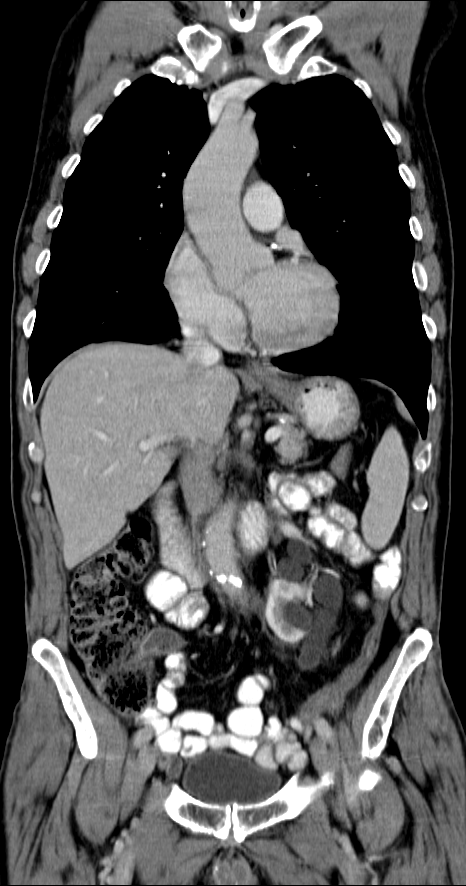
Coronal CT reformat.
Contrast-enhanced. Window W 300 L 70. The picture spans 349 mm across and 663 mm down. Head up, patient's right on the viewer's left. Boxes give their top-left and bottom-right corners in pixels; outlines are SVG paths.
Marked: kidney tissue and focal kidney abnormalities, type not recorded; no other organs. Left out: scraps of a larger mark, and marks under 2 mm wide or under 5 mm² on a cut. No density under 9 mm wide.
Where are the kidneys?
The right kidney is not seen on this cut. Left kidney tissue: x1=263 y1=577 x2=311 y2=645.
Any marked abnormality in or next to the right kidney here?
No.
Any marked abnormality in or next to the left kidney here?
No. No focal abnormality is marked in the left kidney on this image.